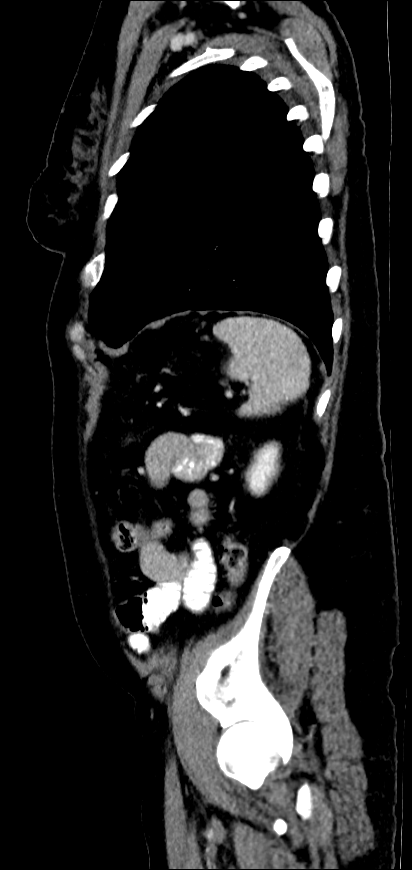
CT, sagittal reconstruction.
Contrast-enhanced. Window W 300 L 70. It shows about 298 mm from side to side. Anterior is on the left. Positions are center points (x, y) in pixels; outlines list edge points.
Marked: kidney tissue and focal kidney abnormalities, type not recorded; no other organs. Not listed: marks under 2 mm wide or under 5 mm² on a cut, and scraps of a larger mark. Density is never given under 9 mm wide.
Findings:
Left kidney tissue: outline (270, 445) (275, 445) (278, 450) (276, 475) (272, 478) (272, 483) (265, 491) (261, 494) (256, 494) (251, 490) (249, 485) (248, 472) (253, 465) (256, 455) (264, 447).
No focal abnormality is marked in the left kidney on this image.